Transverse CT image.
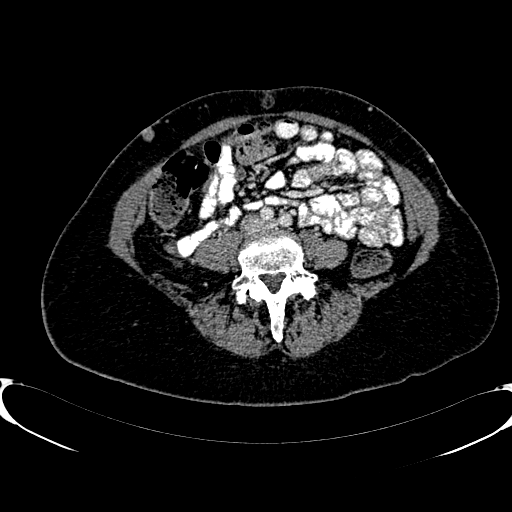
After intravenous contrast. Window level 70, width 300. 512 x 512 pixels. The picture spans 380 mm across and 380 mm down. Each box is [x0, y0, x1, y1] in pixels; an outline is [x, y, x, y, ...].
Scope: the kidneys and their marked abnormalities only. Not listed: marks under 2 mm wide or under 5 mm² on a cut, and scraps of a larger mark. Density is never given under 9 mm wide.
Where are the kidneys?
The slice lies below the level of the kidneys, by roughly 3 cm; no kidney tissue is cut.
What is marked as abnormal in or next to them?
None.